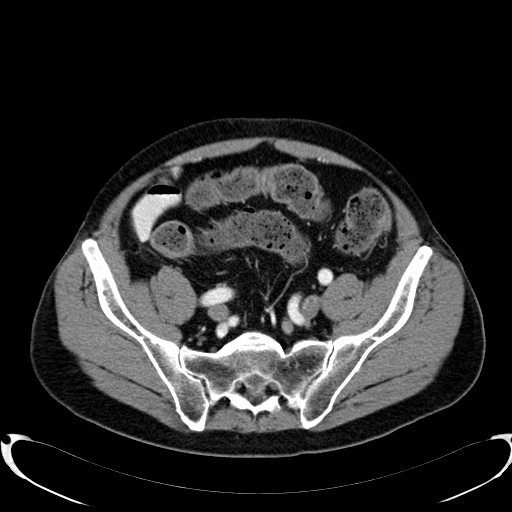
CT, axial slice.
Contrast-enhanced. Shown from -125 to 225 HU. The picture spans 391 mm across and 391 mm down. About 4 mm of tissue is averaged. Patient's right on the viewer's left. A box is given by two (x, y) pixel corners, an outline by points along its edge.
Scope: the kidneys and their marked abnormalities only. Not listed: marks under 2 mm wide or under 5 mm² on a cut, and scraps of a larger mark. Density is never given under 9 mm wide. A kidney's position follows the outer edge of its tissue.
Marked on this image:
The slice lies below the level of the kidney, by about 8 cm; no kidney tissue is cut.